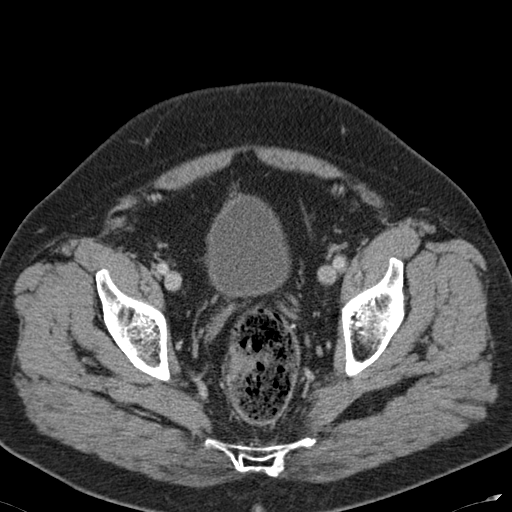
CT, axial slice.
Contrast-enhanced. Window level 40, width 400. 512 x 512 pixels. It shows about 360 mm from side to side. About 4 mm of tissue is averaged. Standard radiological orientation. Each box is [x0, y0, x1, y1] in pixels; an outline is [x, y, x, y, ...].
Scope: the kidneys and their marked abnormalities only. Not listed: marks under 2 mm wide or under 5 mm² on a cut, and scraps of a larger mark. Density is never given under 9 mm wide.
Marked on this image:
No kidney is on this slice, which lies about 15 cm below the level of the kidneys.